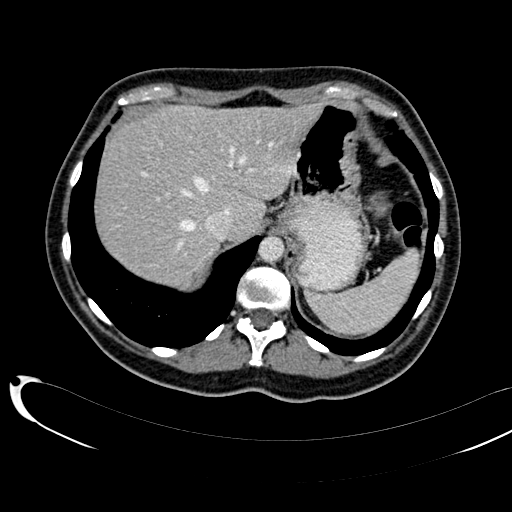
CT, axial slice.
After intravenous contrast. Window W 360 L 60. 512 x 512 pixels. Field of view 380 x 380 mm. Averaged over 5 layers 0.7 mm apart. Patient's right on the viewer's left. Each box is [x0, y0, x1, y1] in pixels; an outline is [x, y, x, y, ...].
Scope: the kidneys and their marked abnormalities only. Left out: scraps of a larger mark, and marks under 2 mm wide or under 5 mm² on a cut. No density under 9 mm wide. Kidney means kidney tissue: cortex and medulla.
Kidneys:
No kidney is on this slice, which lies less than 3 cm above the level of the kidneys.